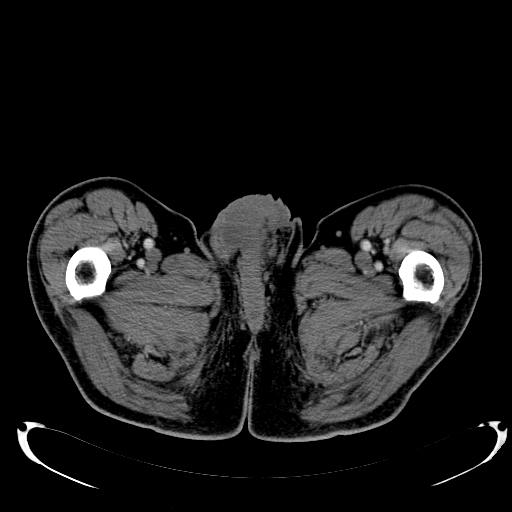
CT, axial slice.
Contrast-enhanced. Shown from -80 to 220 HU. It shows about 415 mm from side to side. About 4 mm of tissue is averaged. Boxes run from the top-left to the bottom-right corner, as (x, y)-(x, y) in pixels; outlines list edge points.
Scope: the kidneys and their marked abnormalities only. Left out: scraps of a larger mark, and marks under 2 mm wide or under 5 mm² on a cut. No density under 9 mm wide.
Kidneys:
This slice is roughly 25 cm below the level of the kidneys and shows no kidney.